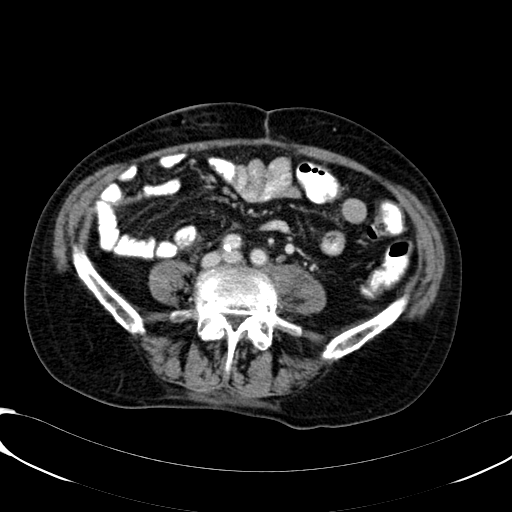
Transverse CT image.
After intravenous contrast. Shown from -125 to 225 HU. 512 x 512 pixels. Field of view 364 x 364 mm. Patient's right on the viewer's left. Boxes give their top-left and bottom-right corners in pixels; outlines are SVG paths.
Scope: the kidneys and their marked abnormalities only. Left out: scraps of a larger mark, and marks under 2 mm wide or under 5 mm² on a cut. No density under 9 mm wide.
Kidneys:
This slice is less than 3 cm below the level of the kidneys and shows no kidney.